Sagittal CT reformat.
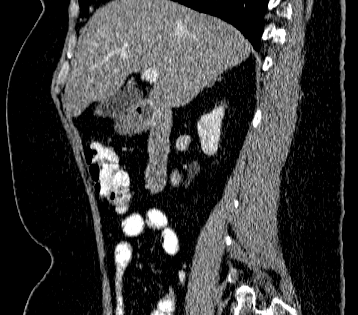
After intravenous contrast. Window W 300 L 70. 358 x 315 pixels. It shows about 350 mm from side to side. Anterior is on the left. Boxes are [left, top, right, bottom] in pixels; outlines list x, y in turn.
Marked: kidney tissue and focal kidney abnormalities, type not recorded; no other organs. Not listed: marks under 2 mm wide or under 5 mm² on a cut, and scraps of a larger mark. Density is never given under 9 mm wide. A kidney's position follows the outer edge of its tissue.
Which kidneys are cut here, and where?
Right kidney tissue: in two parts, [169, 170, 182, 186] and outline [219, 109, 223, 109, 223, 118, 220, 120, 220, 134, 217, 147, 214, 154, 206, 154, 202, 149, 200, 132, 197, 127, 202, 117, 205, 115, 211, 114, 214, 111, 217, 111].
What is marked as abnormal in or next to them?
No lesion is recorded in the right kidney on this cut.